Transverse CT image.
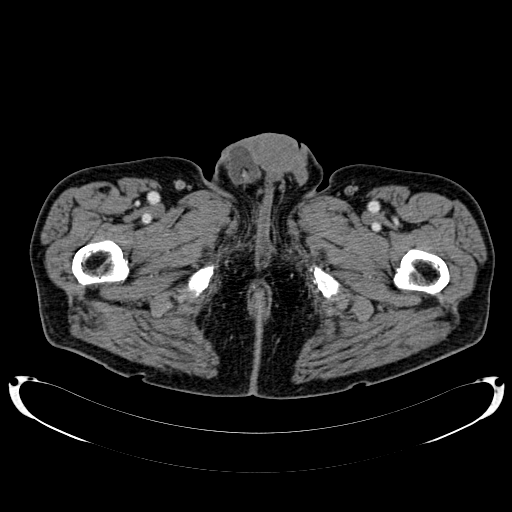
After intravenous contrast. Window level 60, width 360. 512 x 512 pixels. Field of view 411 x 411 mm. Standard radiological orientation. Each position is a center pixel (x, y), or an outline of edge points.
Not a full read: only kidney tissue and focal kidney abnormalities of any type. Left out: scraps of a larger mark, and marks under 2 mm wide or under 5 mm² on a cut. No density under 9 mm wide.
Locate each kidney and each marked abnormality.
The slice lies below the level of the kidneys, by about 22 cm; no kidney tissue is cut.